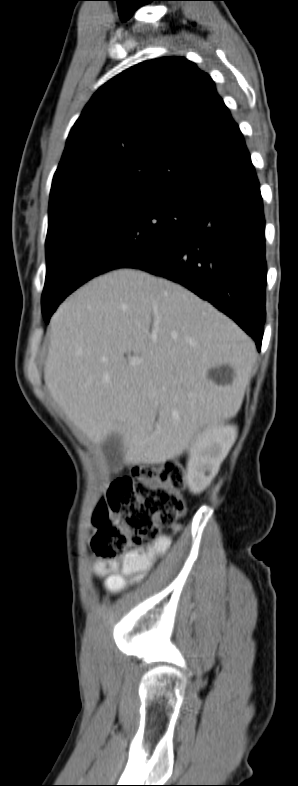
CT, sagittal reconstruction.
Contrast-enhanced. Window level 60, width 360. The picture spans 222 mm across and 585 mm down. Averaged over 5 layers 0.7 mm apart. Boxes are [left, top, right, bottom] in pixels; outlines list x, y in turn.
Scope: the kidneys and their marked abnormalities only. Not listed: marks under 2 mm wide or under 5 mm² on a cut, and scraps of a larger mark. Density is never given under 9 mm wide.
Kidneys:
Right kidney tissue: outline [219, 423, 231, 423, 236, 426, 238, 430, 236, 441, 223, 461, 220, 470, 213, 480, 212, 484, 199, 494, 192, 494, 188, 491, 186, 483, 184, 481, 184, 474, 186, 471, 186, 466, 193, 441, 205, 429].
Focal abnormality of the right kidney, lower third, 5 x 4 mm, at [203, 469, 211, 478].